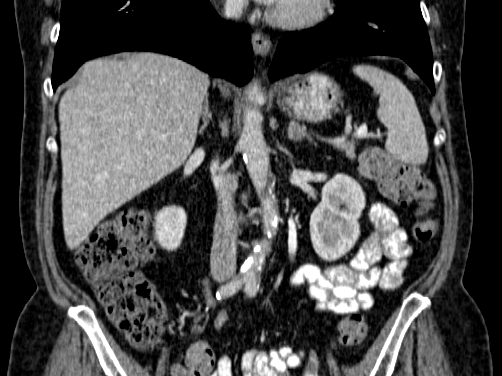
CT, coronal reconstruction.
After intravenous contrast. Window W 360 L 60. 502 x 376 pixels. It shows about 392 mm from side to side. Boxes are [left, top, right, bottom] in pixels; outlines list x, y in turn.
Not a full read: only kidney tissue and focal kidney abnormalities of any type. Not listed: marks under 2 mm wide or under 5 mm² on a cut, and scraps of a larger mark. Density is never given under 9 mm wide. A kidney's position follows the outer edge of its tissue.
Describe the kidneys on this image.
Right kidney tissue: [153, 205, 189, 252]. Left kidney tissue: [308, 171, 368, 261].
The left kidney has a focal abnormality of 0.7 x 0.4 cm, at [338, 203, 349, 210].
No focal abnormality is marked in the right kidney on this image.